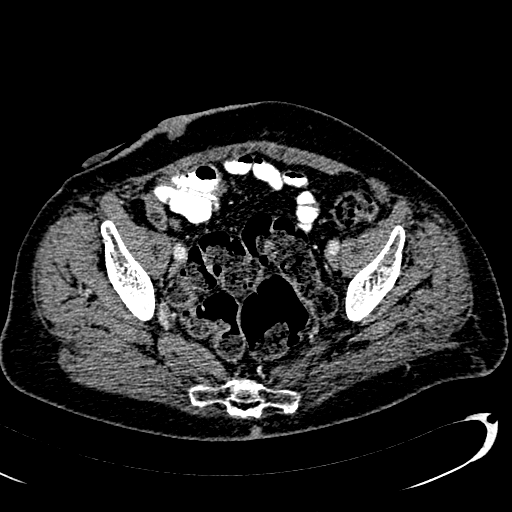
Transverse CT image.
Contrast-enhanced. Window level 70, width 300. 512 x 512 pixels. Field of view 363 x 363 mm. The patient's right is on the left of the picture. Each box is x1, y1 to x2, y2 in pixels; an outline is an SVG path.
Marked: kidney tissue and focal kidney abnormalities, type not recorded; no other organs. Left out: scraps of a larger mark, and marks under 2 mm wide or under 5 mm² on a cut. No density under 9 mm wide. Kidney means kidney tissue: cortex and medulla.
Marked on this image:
No kidney is on this slice, which lies roughly 9 cm below the level of the kidneys.